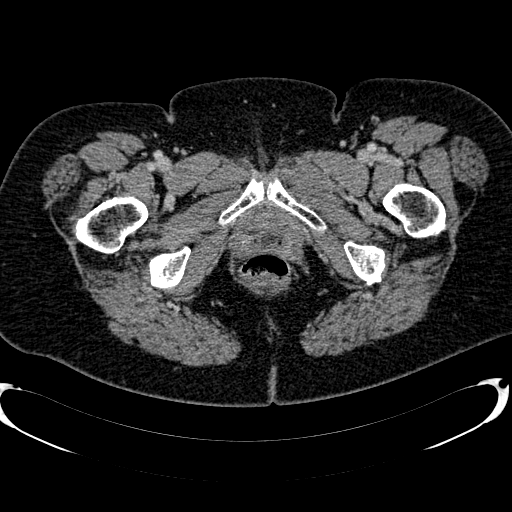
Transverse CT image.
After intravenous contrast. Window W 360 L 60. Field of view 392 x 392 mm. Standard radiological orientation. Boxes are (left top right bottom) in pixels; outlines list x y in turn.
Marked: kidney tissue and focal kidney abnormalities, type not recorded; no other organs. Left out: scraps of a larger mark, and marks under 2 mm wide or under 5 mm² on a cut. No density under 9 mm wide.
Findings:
The slice lies below the level of the kidneys, by about 19 cm; no kidney tissue is cut.